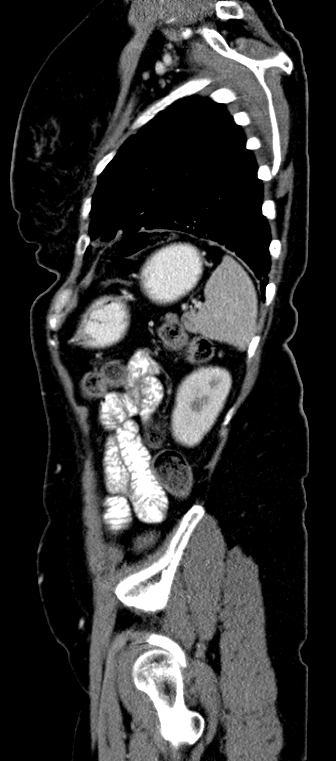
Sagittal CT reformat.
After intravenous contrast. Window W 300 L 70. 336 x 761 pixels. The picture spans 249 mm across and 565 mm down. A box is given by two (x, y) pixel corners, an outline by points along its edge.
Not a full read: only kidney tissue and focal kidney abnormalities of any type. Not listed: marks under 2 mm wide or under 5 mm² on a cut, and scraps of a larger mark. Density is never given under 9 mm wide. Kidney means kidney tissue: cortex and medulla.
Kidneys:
The left renal parenchyma is at (169, 365)-(234, 449).
No focal abnormality is marked in the left kidney on this image.